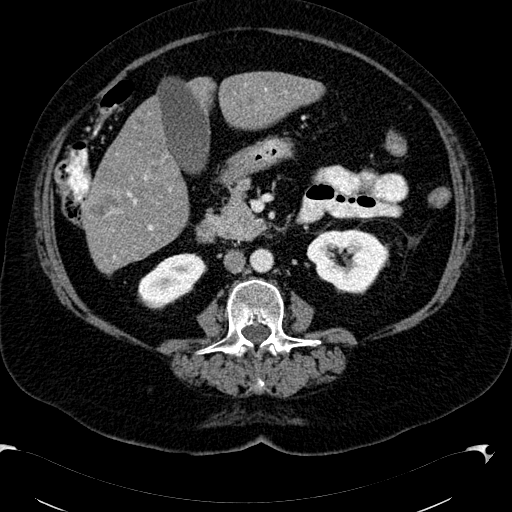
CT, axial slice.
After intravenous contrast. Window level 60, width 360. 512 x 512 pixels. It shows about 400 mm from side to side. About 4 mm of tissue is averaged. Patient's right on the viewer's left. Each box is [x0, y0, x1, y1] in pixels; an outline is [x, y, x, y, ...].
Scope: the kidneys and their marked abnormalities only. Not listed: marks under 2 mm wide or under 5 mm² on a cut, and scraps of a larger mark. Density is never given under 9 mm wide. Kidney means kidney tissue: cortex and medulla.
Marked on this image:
The right renal parenchyma is at [138, 252, 207, 309]; the slice crosses its lower third. The left renal parenchyma is at [305, 228, 390, 294].
No abnormality is recorded in either kidney on this cut.